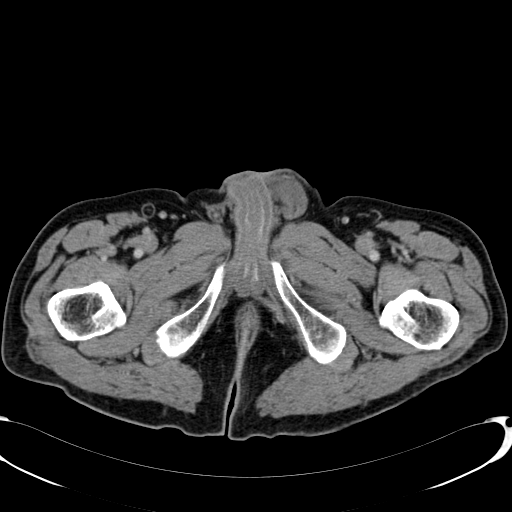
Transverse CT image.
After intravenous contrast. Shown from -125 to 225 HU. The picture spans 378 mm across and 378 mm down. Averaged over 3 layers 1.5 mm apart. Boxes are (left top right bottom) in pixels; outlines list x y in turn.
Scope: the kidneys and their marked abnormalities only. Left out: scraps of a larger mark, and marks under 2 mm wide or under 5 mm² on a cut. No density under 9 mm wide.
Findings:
No kidney is on this slice, which lies roughly 20 cm below the level of the kidneys.